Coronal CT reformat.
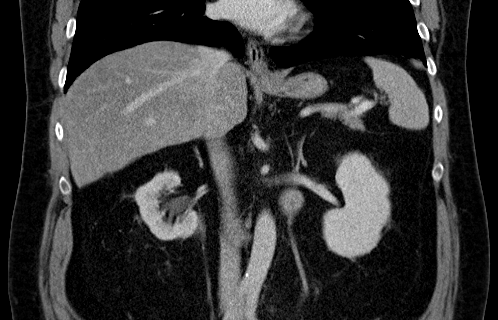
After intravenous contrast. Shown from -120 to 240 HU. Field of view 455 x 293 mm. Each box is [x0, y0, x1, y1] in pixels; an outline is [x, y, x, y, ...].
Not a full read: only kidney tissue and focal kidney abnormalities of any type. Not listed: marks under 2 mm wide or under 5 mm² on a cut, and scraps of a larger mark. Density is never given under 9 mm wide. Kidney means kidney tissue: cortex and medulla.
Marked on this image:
Right kidney tissue: [133, 170, 200, 242]. Left kidney tissue: [320, 150, 393, 261].
No focal abnormality is marked in either kidney on this image.